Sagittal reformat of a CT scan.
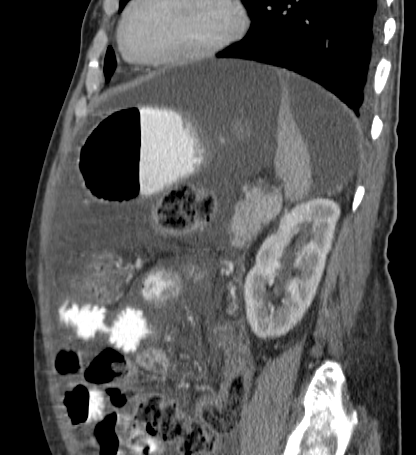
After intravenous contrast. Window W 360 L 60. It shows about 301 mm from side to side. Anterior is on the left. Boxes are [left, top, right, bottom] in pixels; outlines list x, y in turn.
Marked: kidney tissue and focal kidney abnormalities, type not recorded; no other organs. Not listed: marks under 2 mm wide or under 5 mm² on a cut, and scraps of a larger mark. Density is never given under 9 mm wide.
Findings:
Left kidney [243, 197, 342, 341].
No focal lesion is recorded in the left kidney on this cut.